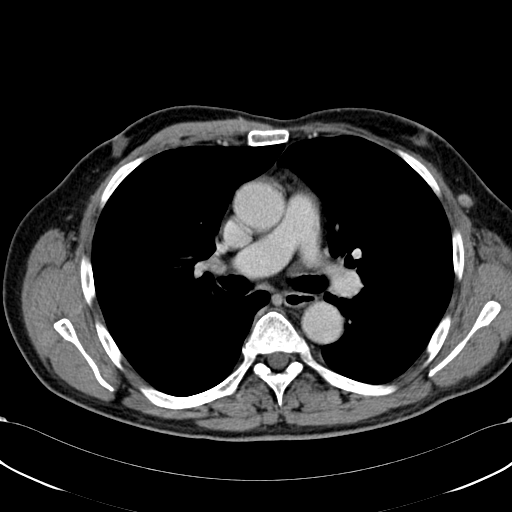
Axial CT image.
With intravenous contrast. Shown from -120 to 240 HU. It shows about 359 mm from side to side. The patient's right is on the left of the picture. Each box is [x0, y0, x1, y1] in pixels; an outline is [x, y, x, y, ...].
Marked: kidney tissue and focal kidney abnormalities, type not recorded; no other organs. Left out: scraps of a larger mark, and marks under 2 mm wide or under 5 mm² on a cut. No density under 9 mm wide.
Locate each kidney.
This slice is about 17 cm above the level of the kidneys and shows no kidney.
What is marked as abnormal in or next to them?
None.